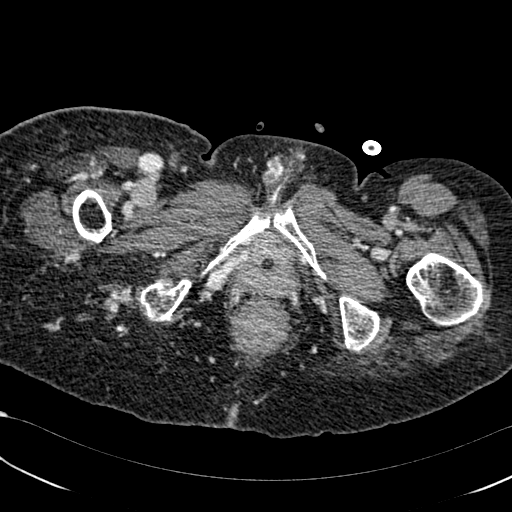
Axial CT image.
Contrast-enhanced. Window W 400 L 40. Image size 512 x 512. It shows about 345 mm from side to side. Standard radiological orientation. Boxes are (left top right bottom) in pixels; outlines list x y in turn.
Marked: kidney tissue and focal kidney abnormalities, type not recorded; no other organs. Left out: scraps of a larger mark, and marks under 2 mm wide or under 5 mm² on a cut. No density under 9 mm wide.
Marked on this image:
This slice is roughly 22 cm below the level of the kidney and shows no kidney.